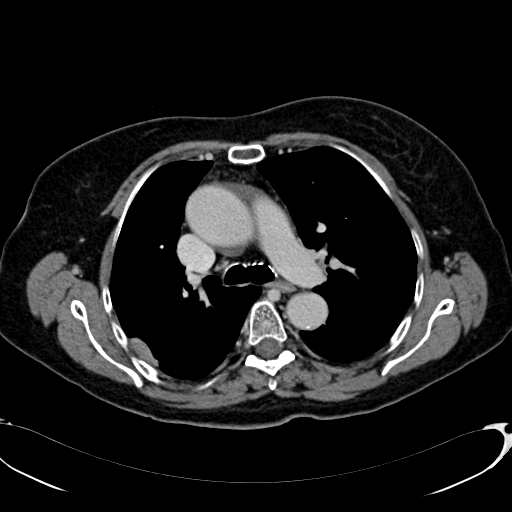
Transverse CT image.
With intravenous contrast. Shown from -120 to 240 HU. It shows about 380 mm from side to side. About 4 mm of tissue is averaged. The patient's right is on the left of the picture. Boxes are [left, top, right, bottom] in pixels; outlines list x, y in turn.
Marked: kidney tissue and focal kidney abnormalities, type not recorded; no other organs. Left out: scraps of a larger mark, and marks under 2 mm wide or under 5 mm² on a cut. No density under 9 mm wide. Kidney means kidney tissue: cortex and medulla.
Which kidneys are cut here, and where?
The slice lies above the level of the kidneys, by about 17 cm; no kidney tissue is cut.
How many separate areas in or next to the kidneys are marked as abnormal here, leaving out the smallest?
None.